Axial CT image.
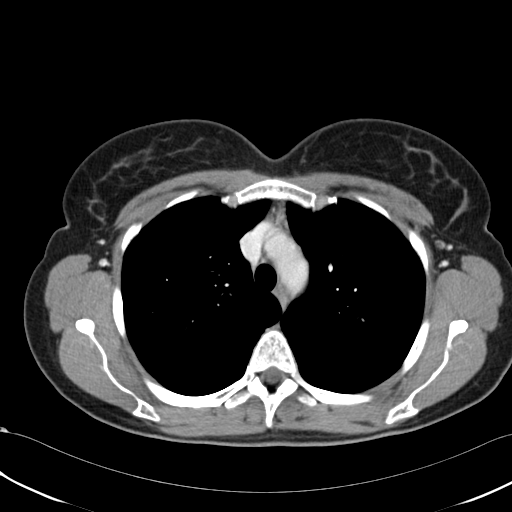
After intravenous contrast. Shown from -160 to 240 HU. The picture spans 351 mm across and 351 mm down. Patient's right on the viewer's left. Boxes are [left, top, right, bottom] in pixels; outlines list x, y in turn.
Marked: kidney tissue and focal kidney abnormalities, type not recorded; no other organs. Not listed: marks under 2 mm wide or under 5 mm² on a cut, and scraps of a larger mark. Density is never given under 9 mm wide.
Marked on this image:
This slice is roughly 17 cm above the level of the kidneys and shows no kidney.